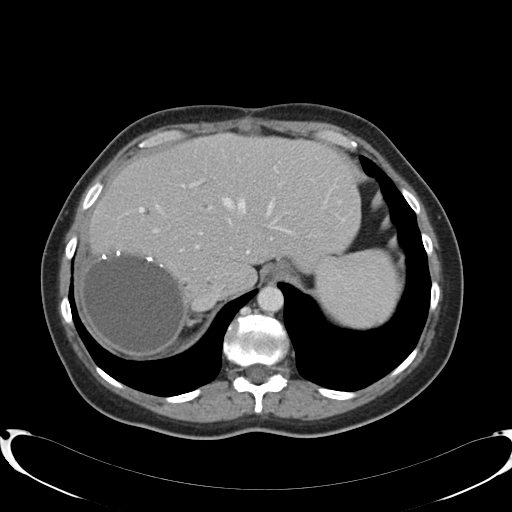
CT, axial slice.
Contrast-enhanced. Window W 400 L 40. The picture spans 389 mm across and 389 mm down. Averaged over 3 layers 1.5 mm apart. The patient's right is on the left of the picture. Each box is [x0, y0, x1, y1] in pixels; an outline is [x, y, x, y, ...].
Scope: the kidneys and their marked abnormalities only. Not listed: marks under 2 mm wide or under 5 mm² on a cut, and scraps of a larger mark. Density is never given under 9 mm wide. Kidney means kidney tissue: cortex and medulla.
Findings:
This slice is less than 3 cm above the level of the kidneys and shows no kidney.